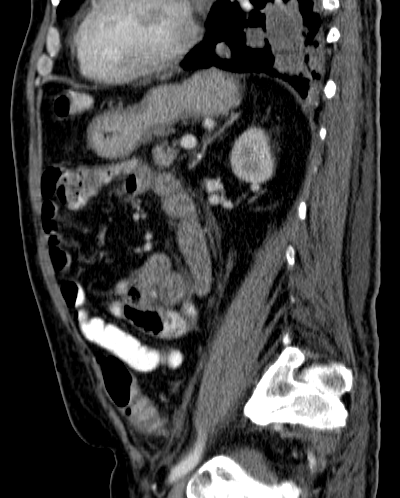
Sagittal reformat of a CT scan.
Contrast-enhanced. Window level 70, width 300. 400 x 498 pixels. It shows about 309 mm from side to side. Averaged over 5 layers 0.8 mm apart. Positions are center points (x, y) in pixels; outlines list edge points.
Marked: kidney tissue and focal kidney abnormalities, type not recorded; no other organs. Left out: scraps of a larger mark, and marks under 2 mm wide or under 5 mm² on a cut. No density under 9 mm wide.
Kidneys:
Left kidney tissue: outline (250, 127) (259, 127) (265, 131) (268, 136) (271, 152) (275, 162) (274, 172) (272, 176) (261, 185) (253, 185) (241, 181) (233, 172) (231, 166) (231, 153) (233, 146) (240, 135).
No focal abnormality is marked in the left kidney on this image.